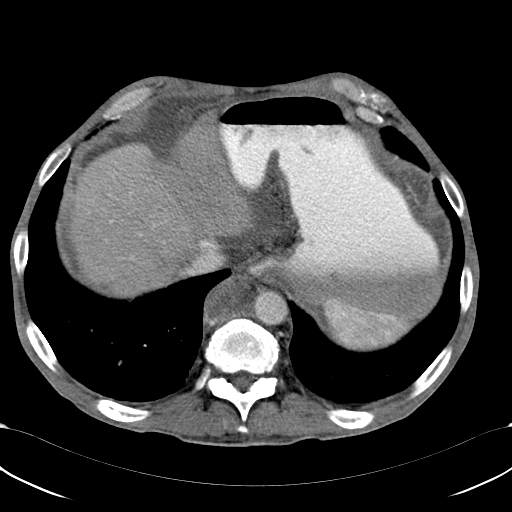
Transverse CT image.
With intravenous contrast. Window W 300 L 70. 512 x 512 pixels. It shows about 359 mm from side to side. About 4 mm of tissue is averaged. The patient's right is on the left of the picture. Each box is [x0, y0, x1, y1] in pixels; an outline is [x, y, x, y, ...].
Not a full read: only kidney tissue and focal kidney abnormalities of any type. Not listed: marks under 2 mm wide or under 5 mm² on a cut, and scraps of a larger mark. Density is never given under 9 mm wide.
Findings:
The slice lies above the level of the kidney, by roughly 7 cm; no kidney tissue is cut.